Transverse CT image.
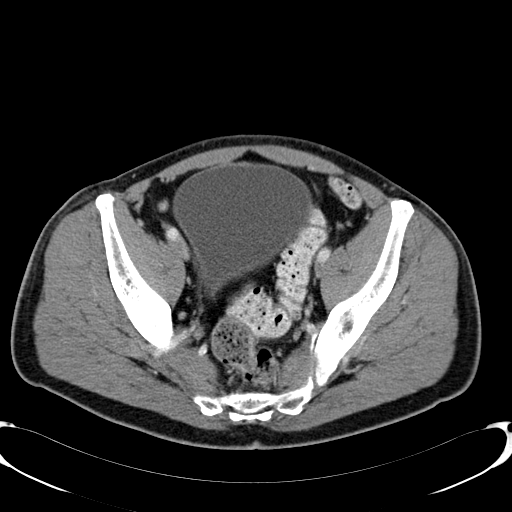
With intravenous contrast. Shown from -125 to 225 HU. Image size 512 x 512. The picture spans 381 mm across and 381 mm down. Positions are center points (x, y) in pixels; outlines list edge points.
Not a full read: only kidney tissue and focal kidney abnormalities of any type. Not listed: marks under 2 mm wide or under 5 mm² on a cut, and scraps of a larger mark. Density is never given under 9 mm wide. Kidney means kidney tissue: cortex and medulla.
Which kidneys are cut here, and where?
No kidney is on this slice, which lies roughly 14 cm below the level of the kidneys.
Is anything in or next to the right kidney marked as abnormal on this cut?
No.
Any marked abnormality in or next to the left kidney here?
No.